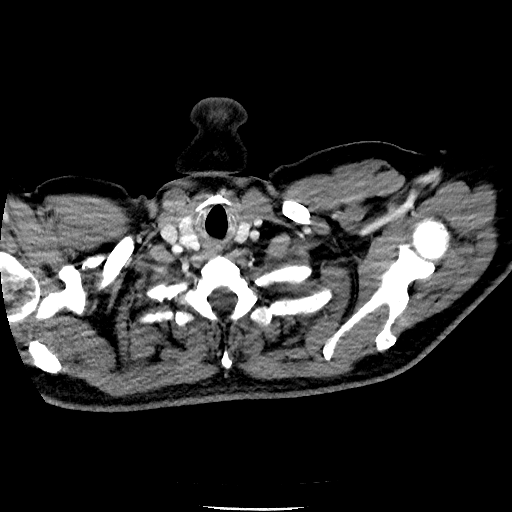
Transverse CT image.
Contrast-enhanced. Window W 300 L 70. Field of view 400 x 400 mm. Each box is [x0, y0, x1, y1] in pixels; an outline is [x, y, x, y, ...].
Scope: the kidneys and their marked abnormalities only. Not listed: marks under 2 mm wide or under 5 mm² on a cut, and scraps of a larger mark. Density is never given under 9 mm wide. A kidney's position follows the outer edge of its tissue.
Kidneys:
The slice lies above the level of the kidney, by roughly 24 cm; no kidney tissue is cut.